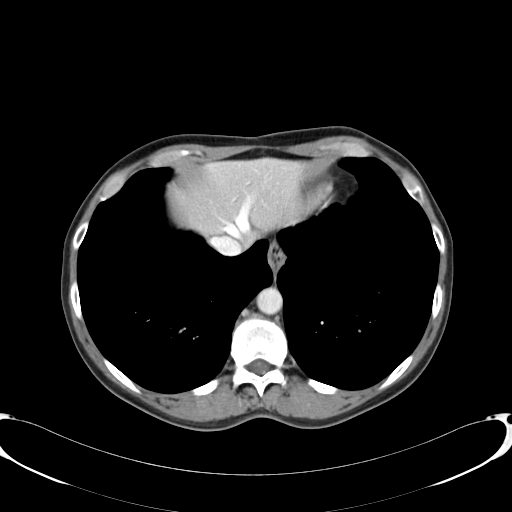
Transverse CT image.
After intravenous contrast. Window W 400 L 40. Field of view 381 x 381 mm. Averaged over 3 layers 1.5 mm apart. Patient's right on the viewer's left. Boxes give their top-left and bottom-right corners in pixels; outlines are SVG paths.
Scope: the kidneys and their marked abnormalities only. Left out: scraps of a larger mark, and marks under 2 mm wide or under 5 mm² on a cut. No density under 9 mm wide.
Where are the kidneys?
No kidney is on this slice, which lies about 4 cm above the level of the kidneys.
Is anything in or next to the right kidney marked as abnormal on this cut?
No.
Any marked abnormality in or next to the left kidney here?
No.